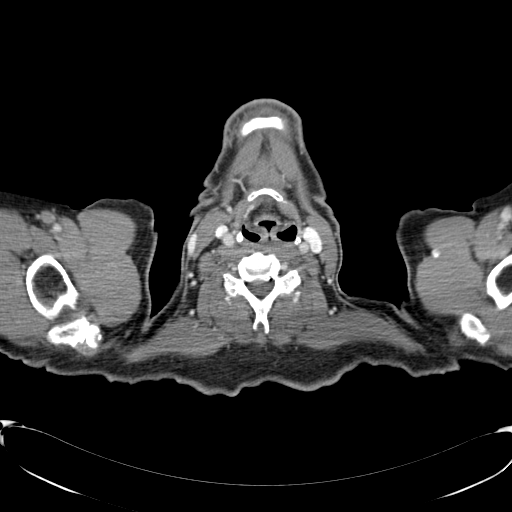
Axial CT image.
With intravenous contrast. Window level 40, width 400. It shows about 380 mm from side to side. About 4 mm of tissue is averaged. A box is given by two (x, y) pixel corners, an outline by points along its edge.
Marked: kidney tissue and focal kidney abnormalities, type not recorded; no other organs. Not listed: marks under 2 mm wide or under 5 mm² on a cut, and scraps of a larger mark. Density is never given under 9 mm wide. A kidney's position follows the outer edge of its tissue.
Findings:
No kidney is on this slice, which lies roughly 31 cm above the level of the kidney.